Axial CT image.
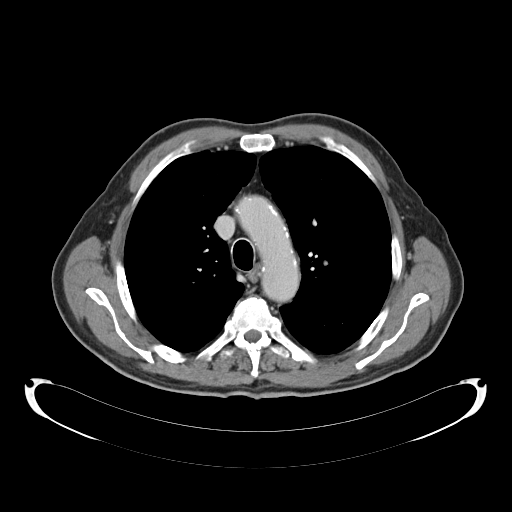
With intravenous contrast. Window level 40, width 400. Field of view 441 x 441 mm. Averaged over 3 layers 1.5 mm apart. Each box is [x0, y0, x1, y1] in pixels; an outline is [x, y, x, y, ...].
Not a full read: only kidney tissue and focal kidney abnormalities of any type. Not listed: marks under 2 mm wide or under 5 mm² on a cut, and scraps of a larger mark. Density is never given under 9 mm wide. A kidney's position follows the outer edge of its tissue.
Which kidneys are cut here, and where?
The slice lies above the level of the kidneys, by roughly 19 cm; no kidney tissue is cut.
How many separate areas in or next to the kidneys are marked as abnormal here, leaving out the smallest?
None.